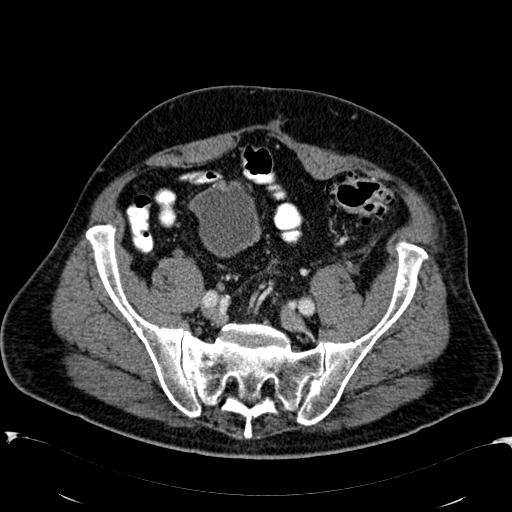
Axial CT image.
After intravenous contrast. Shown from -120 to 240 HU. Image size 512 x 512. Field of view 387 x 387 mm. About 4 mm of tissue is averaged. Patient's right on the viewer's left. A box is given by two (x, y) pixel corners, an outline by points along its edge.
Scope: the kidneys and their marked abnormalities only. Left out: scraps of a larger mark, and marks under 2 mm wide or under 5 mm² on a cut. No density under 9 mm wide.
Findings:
The slice lies below the level of the kidneys, by about 9 cm; no kidney tissue is cut.